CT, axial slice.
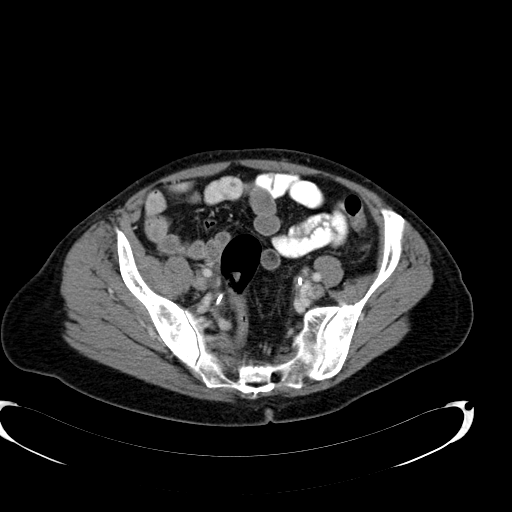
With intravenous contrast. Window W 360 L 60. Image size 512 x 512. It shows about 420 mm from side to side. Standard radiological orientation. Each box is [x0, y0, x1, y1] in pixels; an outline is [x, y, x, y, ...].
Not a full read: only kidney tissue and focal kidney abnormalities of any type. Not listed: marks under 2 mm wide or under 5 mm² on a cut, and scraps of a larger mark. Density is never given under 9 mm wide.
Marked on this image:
This slice is about 11 cm below the level of the kidneys and shows no kidney.